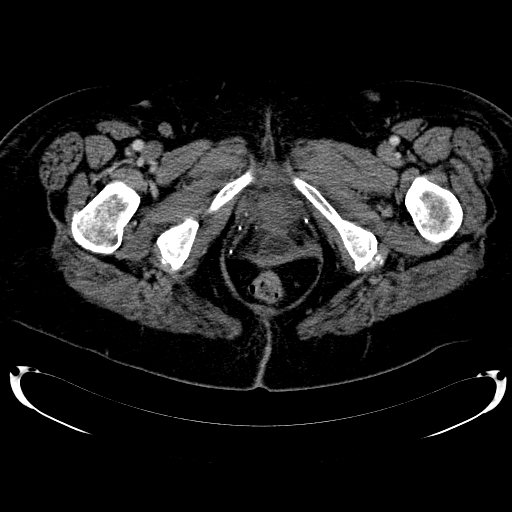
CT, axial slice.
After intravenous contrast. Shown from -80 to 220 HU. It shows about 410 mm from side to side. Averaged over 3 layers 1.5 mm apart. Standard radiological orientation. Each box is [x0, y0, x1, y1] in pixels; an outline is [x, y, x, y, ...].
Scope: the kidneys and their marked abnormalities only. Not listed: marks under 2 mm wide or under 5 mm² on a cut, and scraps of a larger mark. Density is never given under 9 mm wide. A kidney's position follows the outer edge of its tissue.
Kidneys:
This slice is about 20 cm below the level of the kidney and shows no kidney.